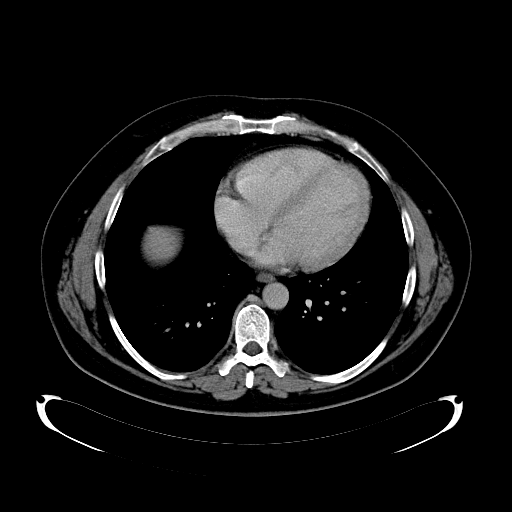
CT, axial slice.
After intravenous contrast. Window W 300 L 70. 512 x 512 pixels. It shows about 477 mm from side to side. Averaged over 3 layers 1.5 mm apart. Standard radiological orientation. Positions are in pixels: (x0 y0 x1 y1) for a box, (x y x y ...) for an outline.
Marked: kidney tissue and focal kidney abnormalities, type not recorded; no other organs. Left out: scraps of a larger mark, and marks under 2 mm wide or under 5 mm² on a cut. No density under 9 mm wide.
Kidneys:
The slice lies above the level of the kidneys, by about 10 cm; no kidney tissue is cut.